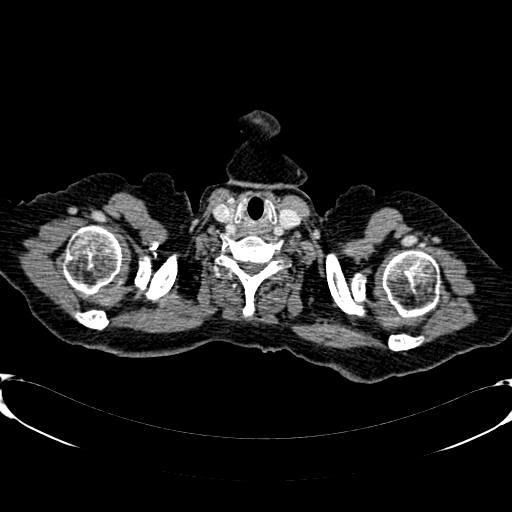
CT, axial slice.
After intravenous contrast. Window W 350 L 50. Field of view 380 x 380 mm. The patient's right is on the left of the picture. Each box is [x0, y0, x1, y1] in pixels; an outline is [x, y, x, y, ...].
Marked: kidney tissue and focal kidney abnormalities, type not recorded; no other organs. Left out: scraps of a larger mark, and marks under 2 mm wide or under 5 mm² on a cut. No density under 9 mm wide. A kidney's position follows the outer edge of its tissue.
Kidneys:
The slice lies above the level of the kidney, by roughly 31 cm; no kidney tissue is cut.